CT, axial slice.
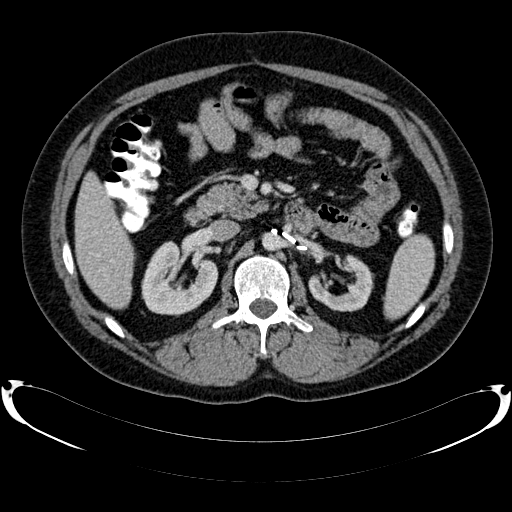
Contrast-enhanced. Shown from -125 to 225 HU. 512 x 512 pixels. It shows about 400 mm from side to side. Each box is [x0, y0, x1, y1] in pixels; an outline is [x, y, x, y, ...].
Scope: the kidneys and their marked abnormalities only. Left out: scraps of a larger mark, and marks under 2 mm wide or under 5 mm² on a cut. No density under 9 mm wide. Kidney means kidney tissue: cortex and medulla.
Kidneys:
The right renal parenchyma is at [140, 240, 220, 317]. Left kidney tissue: [308, 254, 374, 313]; the slice crosses its mid portion.
No focal abnormality is marked in either kidney on this image.